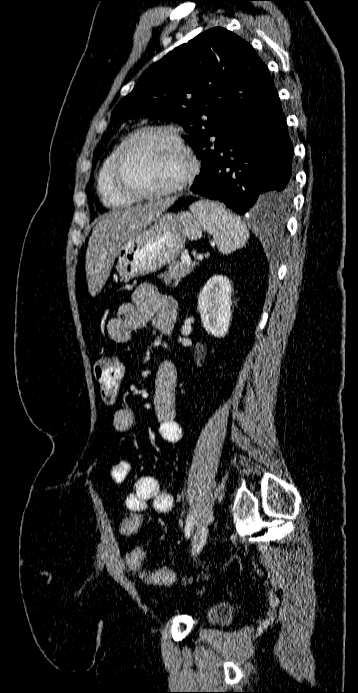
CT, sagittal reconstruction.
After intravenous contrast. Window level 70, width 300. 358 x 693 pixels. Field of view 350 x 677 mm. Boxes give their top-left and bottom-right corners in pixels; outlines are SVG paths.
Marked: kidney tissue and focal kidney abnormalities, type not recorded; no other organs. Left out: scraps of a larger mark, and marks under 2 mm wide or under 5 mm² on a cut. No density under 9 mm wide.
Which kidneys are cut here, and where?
Left kidney tissue: outline M214 275H223L225 278H228L231 287L230 300L232 306L230 308L229 326L227 328V332L223 336L212 335L206 330V327L201 321V311L199 307L200 292L203 286Z.
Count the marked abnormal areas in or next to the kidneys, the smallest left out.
None.
No abnormality is recorded in the left kidney on this cut.